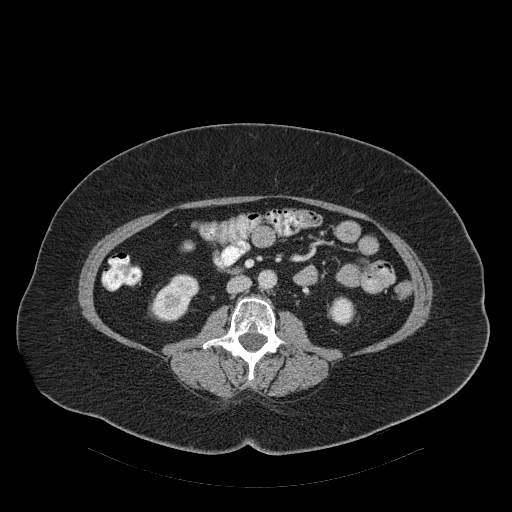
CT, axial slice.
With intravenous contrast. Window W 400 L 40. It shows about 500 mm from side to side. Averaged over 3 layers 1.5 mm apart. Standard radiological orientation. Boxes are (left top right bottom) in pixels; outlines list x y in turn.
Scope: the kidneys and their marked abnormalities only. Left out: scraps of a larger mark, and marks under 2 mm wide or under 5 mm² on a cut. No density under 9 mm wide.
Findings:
The right renal parenchyma is at (151 274 200 321), cut through its lower pole. Left kidney tissue: (330 298 355 324), at the level of its lower pole.
No focal abnormality is recorded in either kidney on this cut.